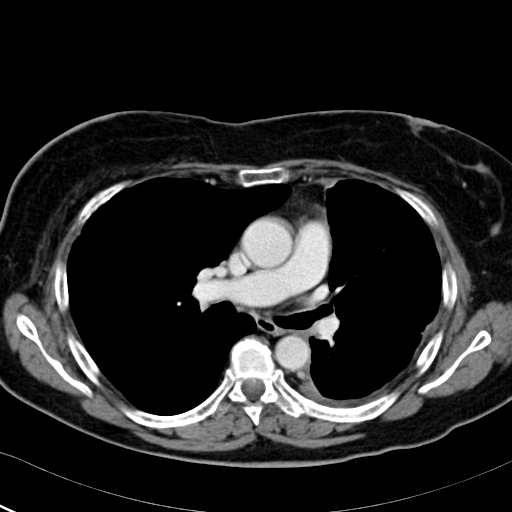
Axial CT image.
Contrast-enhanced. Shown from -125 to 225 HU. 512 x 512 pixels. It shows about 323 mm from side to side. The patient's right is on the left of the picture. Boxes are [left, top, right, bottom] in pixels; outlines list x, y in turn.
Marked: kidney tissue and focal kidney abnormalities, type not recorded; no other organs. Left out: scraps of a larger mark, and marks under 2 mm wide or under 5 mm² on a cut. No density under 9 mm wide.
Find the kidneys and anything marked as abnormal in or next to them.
No kidney is on this slice, which lies roughly 15 cm above the level of the kidneys.